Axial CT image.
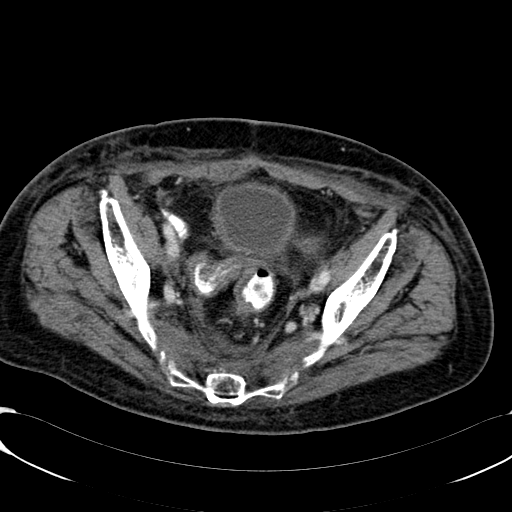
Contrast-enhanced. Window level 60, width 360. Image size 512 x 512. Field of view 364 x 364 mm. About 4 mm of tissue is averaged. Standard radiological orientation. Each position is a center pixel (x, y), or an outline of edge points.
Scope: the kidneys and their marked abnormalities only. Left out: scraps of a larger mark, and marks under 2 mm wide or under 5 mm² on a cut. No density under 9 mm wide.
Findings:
The slice lies below the level of the kidneys, by about 10 cm; no kidney tissue is cut.